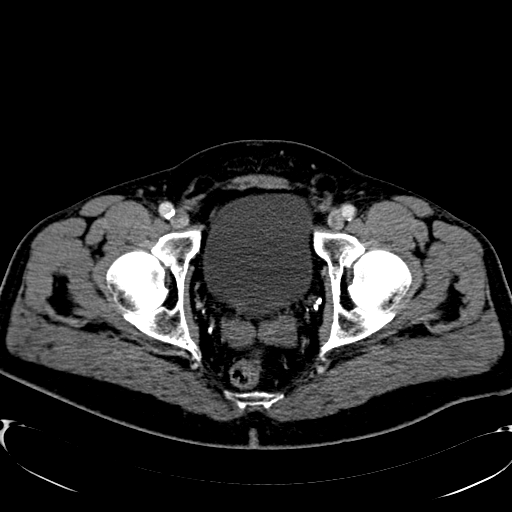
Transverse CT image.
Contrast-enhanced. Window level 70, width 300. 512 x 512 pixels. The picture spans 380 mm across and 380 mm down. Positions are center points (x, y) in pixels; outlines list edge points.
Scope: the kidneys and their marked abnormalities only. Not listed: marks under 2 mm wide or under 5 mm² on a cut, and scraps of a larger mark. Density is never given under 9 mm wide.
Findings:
The slice lies below the level of the kidney, by roughly 18 cm; no kidney tissue is cut.